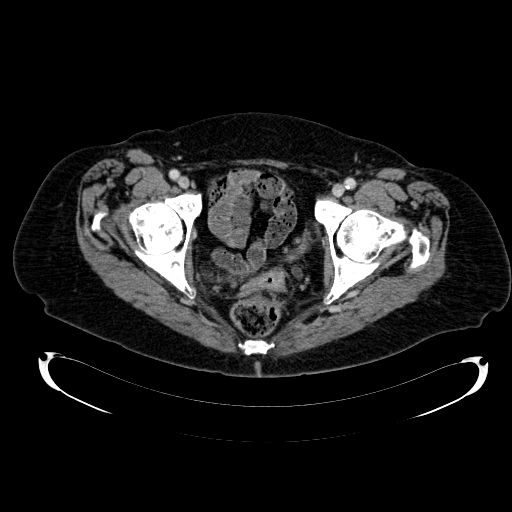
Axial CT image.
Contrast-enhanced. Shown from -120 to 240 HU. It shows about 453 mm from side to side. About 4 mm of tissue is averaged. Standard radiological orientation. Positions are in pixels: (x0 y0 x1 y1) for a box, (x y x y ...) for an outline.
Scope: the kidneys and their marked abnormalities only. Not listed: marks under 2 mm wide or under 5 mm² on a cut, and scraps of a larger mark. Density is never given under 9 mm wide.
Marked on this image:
This slice is roughly 15 cm below the level of the kidneys and shows no kidney.